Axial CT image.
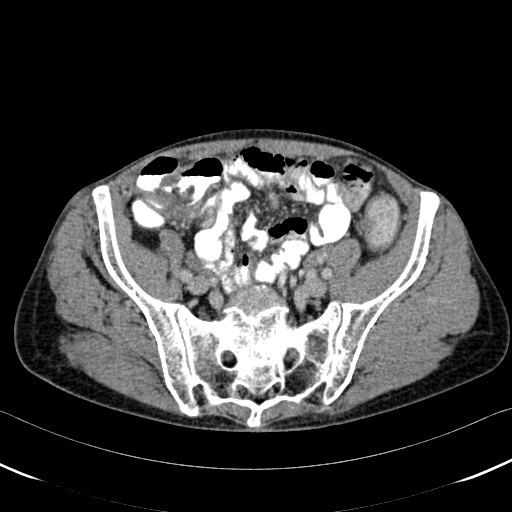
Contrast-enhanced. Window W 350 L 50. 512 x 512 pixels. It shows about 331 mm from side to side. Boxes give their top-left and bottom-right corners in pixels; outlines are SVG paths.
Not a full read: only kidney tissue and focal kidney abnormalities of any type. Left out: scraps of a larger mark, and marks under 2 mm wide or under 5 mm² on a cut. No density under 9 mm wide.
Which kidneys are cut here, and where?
The slice lies below the level of the kidneys, by roughly 3 cm; no kidney tissue is cut.
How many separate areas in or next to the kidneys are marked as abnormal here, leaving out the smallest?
None.